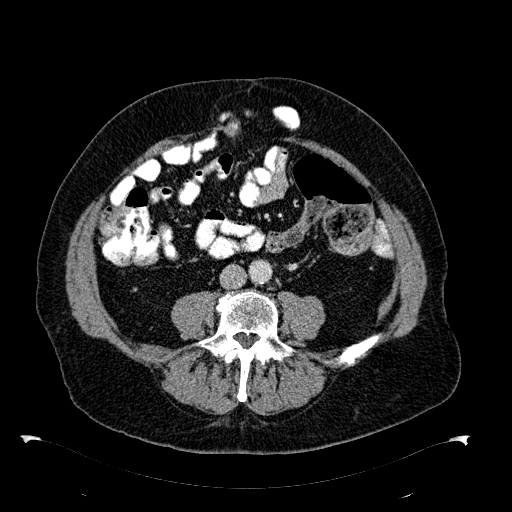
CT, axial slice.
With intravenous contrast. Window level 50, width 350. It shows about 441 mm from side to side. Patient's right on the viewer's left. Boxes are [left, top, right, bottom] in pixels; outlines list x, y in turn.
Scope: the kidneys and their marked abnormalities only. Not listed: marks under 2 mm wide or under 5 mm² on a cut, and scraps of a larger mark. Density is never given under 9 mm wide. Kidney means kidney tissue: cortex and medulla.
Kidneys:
The slice lies below the level of the kidneys, by roughly 3 cm; no kidney tissue is cut.